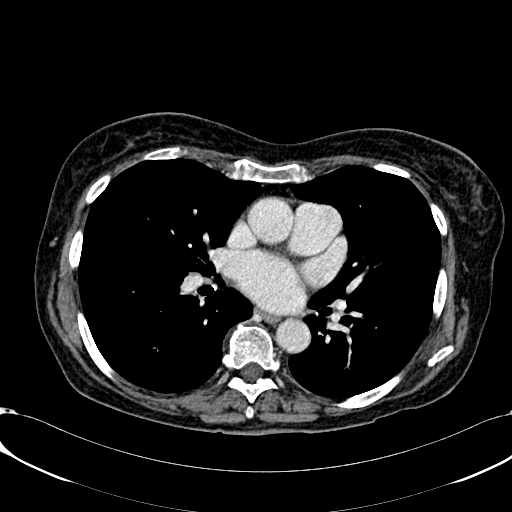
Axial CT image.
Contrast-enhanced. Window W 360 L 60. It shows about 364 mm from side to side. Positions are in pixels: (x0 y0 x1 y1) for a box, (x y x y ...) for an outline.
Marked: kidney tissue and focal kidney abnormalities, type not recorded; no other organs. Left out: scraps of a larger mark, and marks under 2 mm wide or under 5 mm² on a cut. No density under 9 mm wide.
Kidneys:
This slice is about 15 cm above the level of the kidneys and shows no kidney.